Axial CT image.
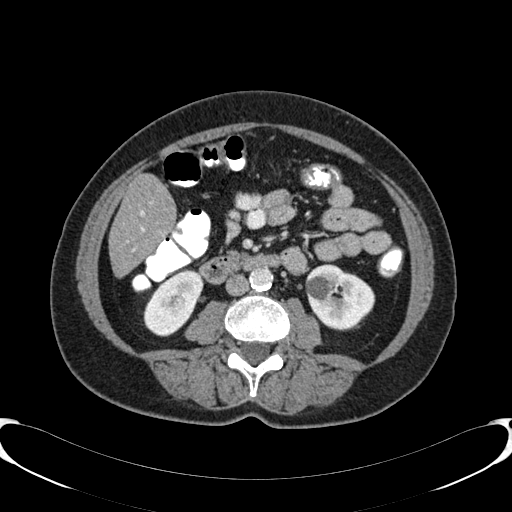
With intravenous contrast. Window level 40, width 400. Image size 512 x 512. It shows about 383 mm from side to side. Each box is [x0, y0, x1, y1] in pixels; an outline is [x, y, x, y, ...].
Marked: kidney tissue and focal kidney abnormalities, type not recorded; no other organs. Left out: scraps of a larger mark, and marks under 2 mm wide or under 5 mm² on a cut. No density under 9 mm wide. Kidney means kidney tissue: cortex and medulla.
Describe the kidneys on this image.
Right kidney tissue: outline [183, 271, 194, 271, 198, 273, 203, 280, 203, 288, 199, 295, 197, 303, 193, 309, 189, 320, 177, 331, 169, 335, 157, 335, 149, 329, 146, 324, 146, 307, 155, 291, 162, 284, 173, 276]; the slice crosses its lower third. Left kidney tissue: outline [323, 265, 334, 265, 345, 273, 348, 273, 361, 279, 367, 283, 373, 291, 375, 299, 372, 309, 356, 325, 350, 328, 334, 329, 328, 327, 318, 318, 311, 308, 307, 293, 317, 299, 323, 300, 331, 289, 329, 282, 324, 277, 316, 276, 307, 281, 309, 274, 313, 269], at the level of its lower third.
| Finding and side | Description | Size on this cut | Attenuation | Position |
|---|---|---|---|---|
| focal lesion, left kidney | medial part | 1.9 x 1.8 cm | mean about 15 HU, close to water in density | [304, 275, 332, 301] |
No focal lesion is recorded in the right kidney on this cut.